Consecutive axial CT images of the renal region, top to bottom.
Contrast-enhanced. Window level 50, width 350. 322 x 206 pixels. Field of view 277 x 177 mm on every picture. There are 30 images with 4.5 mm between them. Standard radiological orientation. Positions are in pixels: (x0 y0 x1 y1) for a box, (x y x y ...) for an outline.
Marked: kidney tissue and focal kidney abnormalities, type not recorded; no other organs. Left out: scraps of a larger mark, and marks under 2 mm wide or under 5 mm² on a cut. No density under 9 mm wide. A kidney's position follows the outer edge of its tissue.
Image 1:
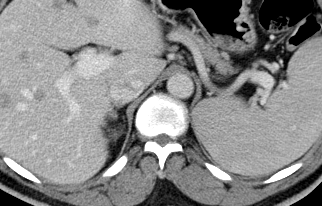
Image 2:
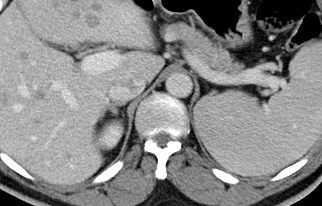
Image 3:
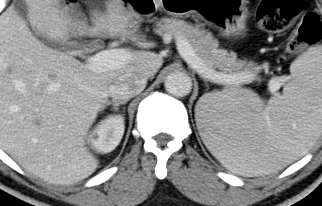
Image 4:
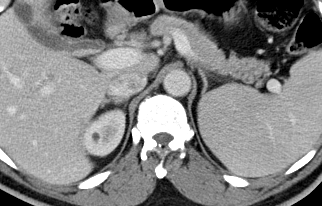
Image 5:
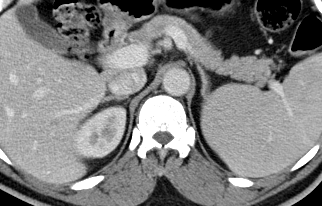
Right kidney: first seen on image 2. On image 5, right kidney (72 105 128 159). The right kidney has a focal abnormality of 8 mm, upper pole, seen from image 3 to 4; on image 4 it is at (90 131 101 143).
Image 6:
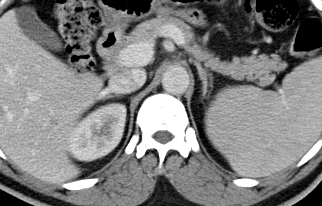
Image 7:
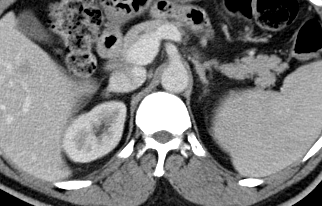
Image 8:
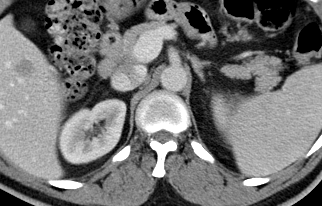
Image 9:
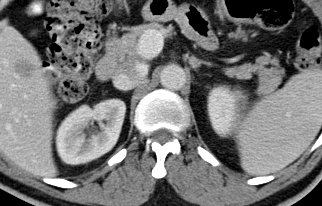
Left kidney: first seen on image 8. Image 7: right kidney (63 100 128 164). No focal abnormality is marked on images 6 to 9.
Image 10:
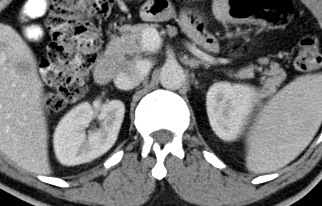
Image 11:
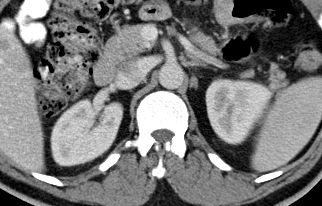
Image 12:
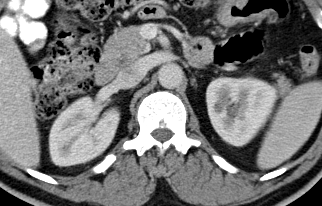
On image 10, right kidney (52 98 127 167) and left kidney (204 81 261 143). A focal abnormality on the left continues beyond image 12.
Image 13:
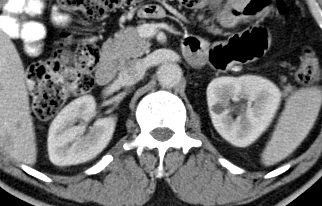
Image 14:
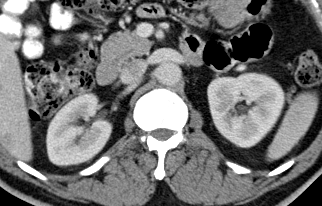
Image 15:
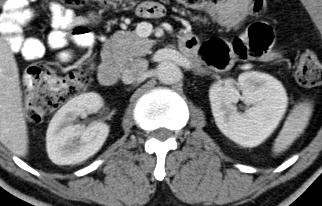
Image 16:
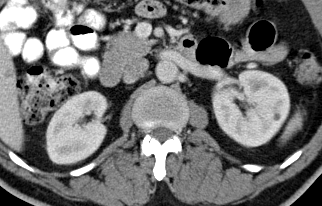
Image 16: right kidney (44 89 109 167) and left kidney (211 69 292 149). 12 mm focal abnormality of the left kidney, medial upper pole, seen from image 12 to 13; on image 13 it is at (210 102 226 115); about 20 HU inside, near water density. 7 mm focal abnormality of the left kidney, lateral interpolar region, on image 16 at (273 112 282 122).
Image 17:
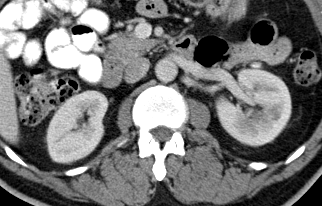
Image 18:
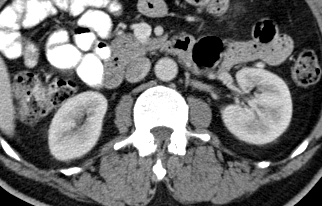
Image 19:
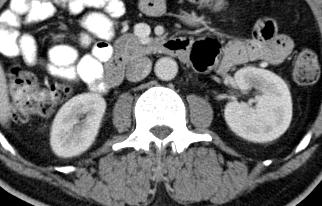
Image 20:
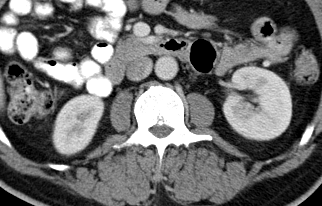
On image 17, right kidney (46 89 110 165) and left kidney (214 68 293 149).
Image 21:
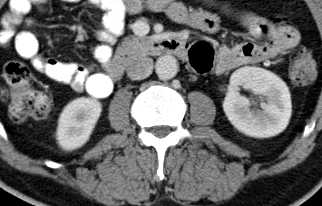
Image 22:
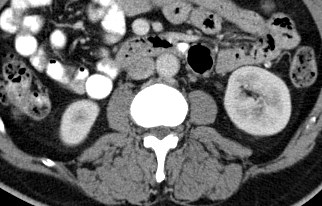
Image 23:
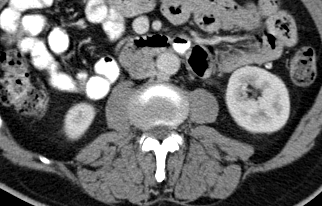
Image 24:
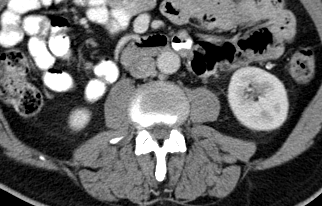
Image 21: right kidney (54 96 104 152) and left kidney (221 64 294 140). Images 21 to 24: no focal abnormality recorded. Right kidney: last seen on image 24.
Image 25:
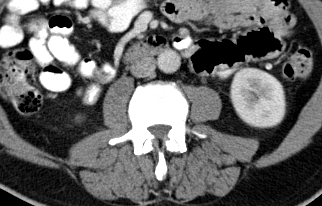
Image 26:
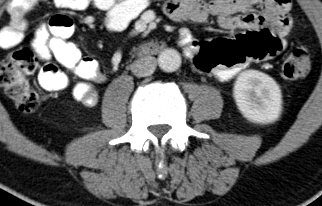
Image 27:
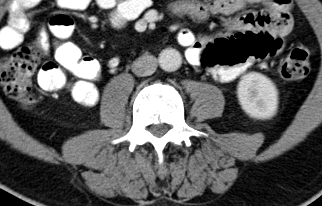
On image 26, left kidney (231 68 284 125). No focal abnormality is marked on images 25 to 27.
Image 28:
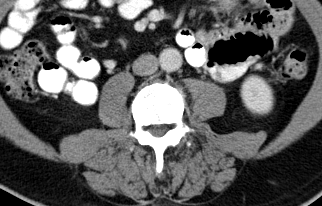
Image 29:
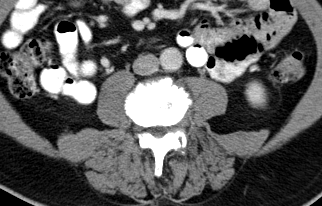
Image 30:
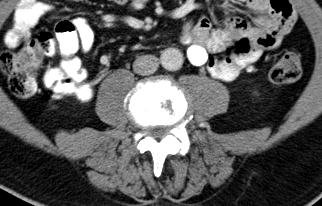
Images 28 to 30: no focal abnormality recorded. The left kidney ends on image 29.
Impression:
Right kidney: about 11.5 cm long, about 170 mL of kidney tissue, one marked focal abnormality.
The left kidney measures about 11 cm from pole to pole (tissue volume about 200 mL), with two marked focal abnormalities.